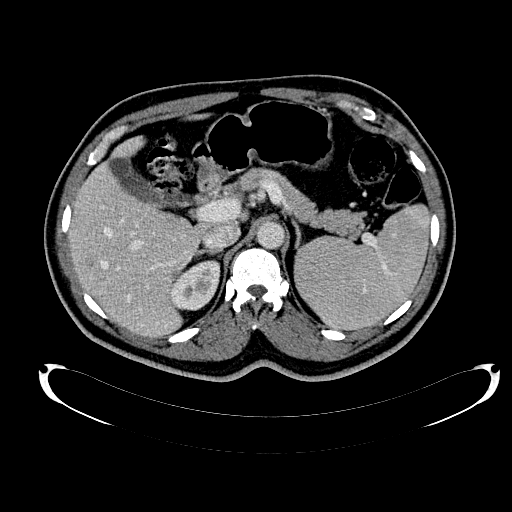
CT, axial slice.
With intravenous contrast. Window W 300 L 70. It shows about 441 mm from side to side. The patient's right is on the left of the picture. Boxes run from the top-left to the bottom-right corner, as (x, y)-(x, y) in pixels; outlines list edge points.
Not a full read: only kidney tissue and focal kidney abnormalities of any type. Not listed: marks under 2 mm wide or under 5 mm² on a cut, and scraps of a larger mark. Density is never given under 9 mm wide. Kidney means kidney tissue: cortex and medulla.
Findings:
Right kidney tissue: outline (203, 261) (216, 261) (220, 267) (219, 282) (214, 295) (207, 304) (205, 304) (202, 308) (197, 310) (187, 310) (176, 307) (171, 300) (171, 291) (174, 283) (182, 273) (187, 271) (190, 267) (199, 264), at the level of its upper pole. No left kidney on this image.
5 mm lesion of the right kidney, at (186, 287)-(193, 295).